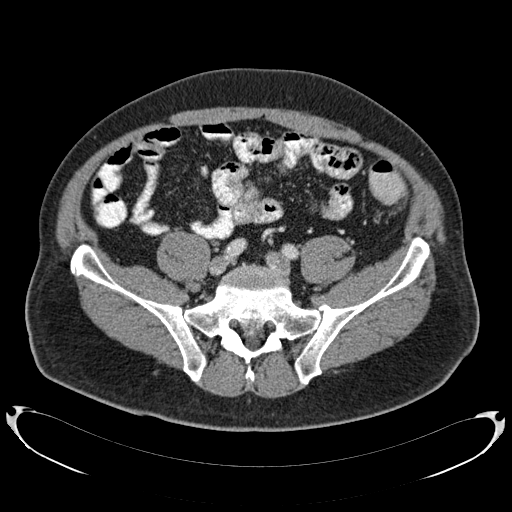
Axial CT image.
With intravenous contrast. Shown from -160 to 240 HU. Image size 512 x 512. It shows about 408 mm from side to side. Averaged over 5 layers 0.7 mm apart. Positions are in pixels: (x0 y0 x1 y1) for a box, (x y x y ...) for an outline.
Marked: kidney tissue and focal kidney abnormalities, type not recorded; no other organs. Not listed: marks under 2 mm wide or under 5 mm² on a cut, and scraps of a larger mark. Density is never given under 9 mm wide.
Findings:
The slice lies below the level of the kidneys, by roughly 3 cm; no kidney tissue is cut.